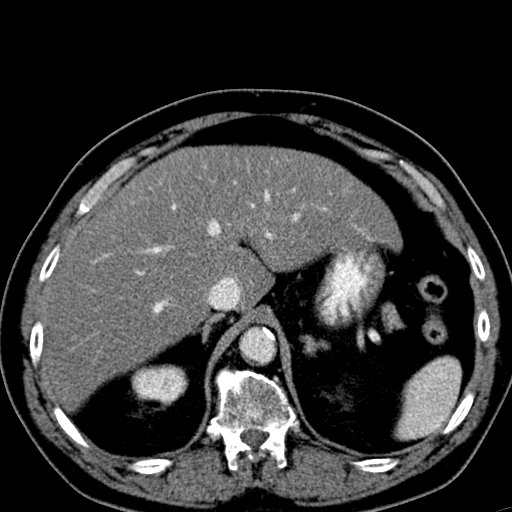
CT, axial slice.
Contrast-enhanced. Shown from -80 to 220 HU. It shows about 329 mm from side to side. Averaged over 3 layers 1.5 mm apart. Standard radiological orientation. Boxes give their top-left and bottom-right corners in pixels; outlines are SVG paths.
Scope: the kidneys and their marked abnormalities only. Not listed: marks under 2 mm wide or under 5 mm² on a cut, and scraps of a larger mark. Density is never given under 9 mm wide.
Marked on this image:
Right kidney x1=129 y1=364 x2=188 y2=403, at the level of its upper pole. The left kidney ends at about this level.
No focal abnormality is recorded in the right kidney on this cut.